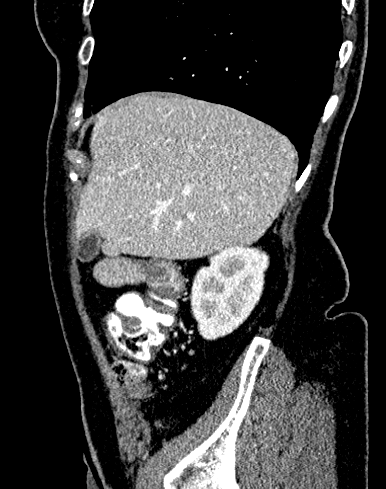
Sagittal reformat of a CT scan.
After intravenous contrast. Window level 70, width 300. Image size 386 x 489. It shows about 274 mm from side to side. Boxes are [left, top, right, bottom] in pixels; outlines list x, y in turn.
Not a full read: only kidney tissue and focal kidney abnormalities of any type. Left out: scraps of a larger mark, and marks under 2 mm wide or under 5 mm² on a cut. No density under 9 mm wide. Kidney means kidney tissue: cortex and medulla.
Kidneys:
Right kidney [190, 244, 271, 341].
The right kidney shows no marked abnormality here.